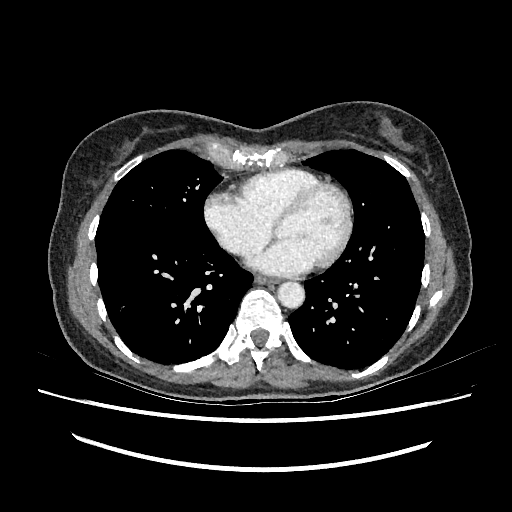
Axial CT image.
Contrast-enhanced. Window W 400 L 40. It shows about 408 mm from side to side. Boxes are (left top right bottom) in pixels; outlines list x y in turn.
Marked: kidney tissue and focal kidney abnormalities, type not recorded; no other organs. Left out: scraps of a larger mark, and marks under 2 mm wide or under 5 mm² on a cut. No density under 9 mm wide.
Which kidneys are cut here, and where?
No kidney is on this slice, which lies about 8 cm above the level of the kidneys.
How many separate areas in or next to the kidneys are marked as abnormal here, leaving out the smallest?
None.